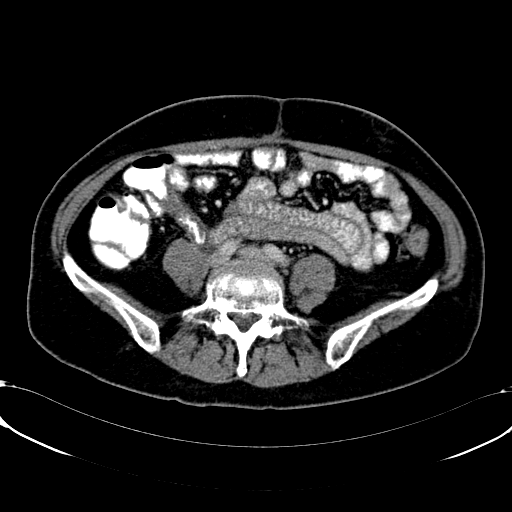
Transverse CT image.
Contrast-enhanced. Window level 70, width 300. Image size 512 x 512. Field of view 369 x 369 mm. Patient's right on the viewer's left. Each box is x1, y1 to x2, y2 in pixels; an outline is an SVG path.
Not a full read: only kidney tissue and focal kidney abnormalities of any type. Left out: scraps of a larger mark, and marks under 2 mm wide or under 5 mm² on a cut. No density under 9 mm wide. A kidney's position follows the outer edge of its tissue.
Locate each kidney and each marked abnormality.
This slice is roughly 4 cm below the level of the kidneys and shows no kidney.